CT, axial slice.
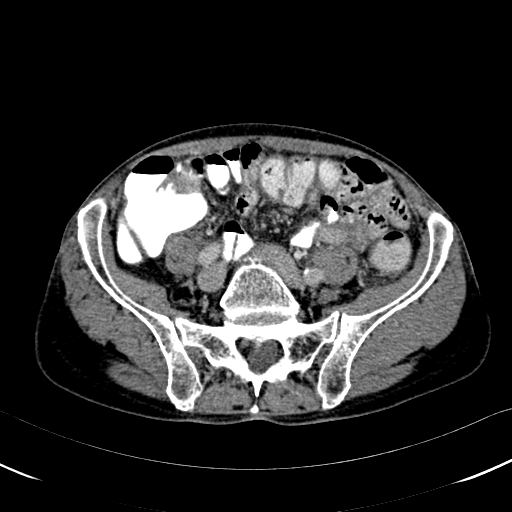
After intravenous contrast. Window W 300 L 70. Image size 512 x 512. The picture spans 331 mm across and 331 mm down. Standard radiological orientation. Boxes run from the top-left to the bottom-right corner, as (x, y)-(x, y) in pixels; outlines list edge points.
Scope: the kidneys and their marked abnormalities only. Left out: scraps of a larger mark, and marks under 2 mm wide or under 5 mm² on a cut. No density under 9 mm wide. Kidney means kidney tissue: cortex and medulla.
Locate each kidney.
No kidney is on this slice, which lies less than 3 cm below the level of the kidneys.
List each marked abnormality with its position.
None.